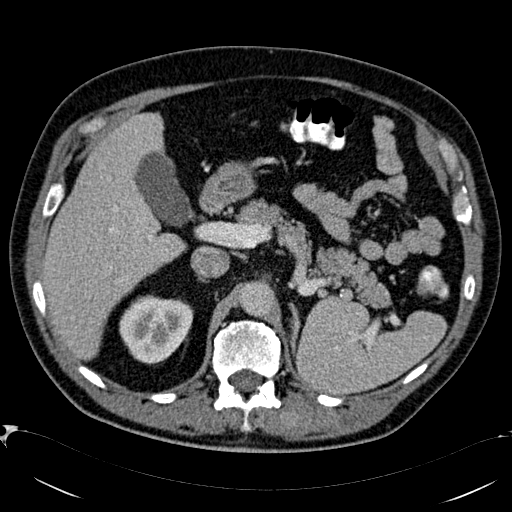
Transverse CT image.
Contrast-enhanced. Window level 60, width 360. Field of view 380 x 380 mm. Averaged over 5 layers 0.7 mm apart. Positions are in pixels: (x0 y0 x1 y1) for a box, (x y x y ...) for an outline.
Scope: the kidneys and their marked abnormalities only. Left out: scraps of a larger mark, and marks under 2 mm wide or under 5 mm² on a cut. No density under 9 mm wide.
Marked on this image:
The right renal parenchyma is at (118 294 195 365), at the level of its upper third. No left kidney on this image.
The right kidney shows no marked lesion here.